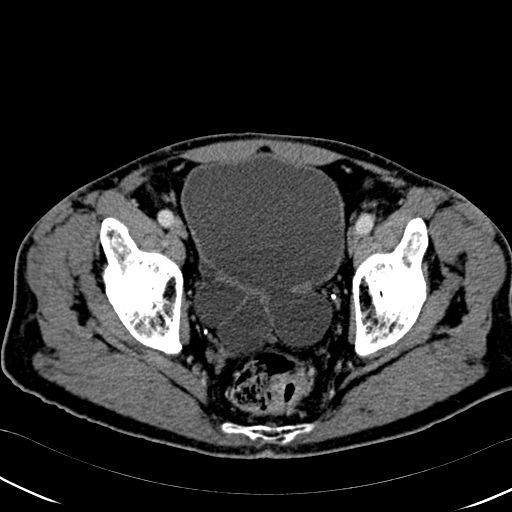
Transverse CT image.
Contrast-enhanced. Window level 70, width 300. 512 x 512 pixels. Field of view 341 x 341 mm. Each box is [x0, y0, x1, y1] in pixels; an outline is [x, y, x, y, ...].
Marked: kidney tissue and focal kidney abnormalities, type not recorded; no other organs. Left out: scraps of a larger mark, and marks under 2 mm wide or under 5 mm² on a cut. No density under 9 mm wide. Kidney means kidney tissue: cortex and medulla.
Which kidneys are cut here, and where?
The slice lies below the level of the kidneys, by about 15 cm; no kidney tissue is cut.
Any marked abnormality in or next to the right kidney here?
No.
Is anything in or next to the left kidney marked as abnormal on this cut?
No.